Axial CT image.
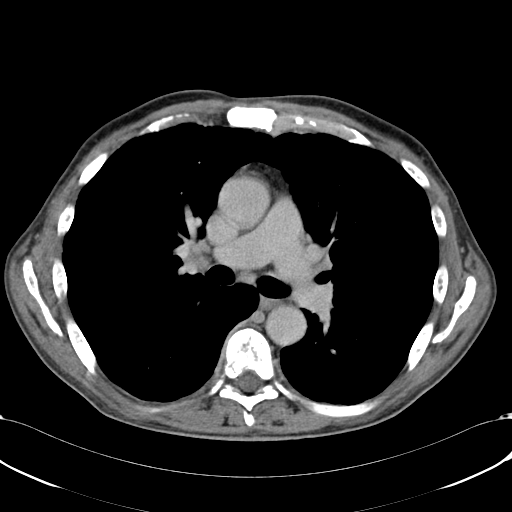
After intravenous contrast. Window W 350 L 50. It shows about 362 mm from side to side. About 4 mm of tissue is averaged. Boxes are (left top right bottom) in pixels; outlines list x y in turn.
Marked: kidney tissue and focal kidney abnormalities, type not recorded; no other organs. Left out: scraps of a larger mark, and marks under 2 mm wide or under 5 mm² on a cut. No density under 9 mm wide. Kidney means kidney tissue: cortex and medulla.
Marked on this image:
The slice lies above the level of the kidneys, by roughly 15 cm; no kidney tissue is cut.